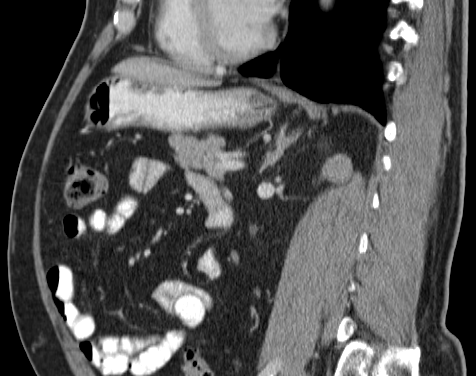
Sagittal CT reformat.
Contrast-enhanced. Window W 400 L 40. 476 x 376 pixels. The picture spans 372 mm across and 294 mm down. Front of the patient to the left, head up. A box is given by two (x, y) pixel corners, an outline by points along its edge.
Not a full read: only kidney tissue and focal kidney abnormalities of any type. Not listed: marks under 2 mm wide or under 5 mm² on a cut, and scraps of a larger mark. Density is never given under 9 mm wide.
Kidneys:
No left kidney tissue is outlined on this cut, only the abnormality.
[{"finding": "abnormality", "kidney": "left", "size": "24 x 22 mm", "density": "about 60 HU inside", "location": "(324, 153)-(353, 185)"}]